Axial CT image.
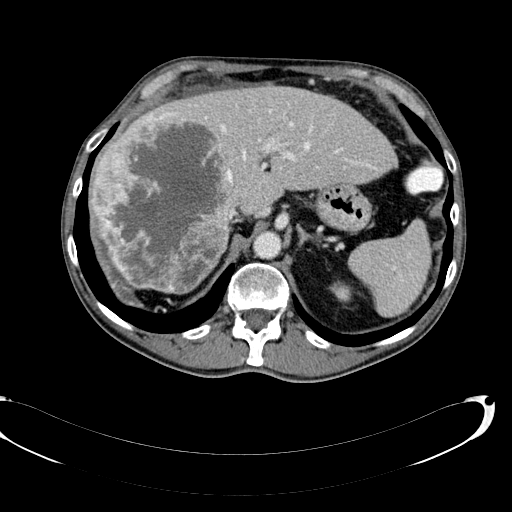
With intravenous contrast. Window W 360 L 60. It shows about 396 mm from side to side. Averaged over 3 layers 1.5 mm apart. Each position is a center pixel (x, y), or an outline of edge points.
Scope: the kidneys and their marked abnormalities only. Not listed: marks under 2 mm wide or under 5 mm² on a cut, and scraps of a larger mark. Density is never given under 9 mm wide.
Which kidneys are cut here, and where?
The right kidney is not seen on this cut. Left kidney tissue: outline (334, 283) (344, 284) (345, 286) (347, 286) (349, 288) (350, 290) (350, 300) (347, 303) (344, 303) (343, 301) (337, 299) (330, 290) (330, 287), at the level of its upper pole.
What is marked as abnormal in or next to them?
The left kidney shows no marked abnormality here.